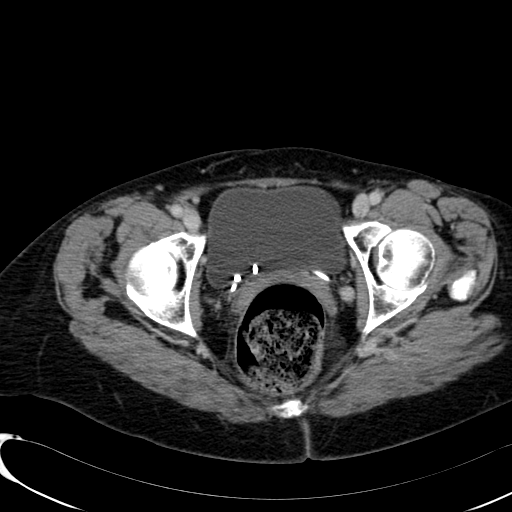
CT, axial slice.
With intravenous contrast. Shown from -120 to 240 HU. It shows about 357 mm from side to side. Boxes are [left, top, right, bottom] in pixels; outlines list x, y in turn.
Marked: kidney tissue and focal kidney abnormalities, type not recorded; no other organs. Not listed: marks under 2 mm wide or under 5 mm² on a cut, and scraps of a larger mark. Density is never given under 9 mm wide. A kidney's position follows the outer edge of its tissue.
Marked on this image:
No kidney is on this slice, which lies about 16 cm below the level of the kidneys.